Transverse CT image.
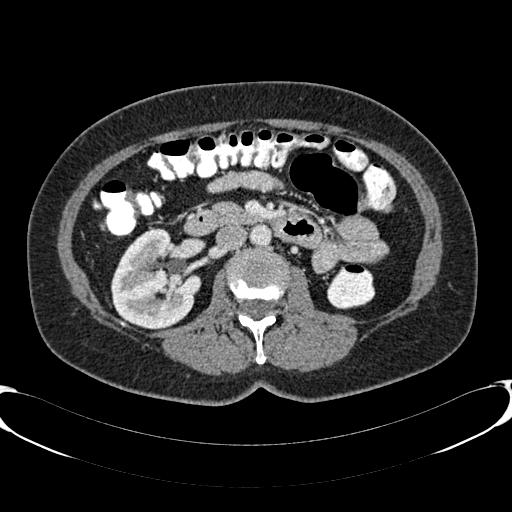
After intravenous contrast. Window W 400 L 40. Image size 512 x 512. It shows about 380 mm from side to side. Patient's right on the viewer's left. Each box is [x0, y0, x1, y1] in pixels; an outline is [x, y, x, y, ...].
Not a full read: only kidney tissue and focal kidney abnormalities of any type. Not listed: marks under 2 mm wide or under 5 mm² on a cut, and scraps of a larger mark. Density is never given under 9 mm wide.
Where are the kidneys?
The right renal parenchyma is at [109, 227, 203, 331]; the slice crosses its mid portion. The left kidney is absent.
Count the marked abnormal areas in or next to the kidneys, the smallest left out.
None.
The right kidney shows no marked focal lesion here.